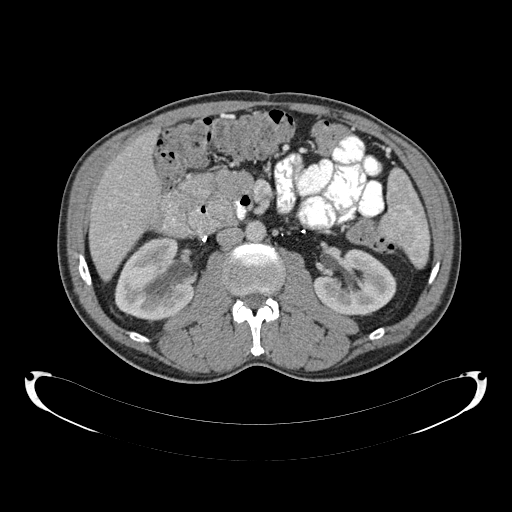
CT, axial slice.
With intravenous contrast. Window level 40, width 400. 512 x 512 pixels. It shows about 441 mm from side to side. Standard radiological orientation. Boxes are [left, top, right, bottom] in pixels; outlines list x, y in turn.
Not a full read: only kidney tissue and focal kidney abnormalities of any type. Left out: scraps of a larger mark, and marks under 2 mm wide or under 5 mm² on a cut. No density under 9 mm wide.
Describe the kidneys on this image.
Right kidney [113, 236, 195, 321], at the level of its mid portion. Left kidney [313, 248, 398, 317]; the slice crosses its mid portion.
No lesion is recorded in the left kidney on this cut.